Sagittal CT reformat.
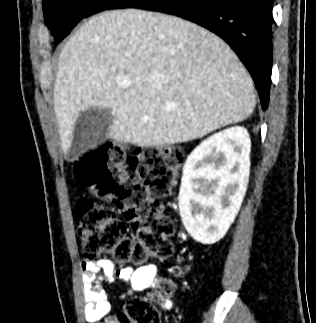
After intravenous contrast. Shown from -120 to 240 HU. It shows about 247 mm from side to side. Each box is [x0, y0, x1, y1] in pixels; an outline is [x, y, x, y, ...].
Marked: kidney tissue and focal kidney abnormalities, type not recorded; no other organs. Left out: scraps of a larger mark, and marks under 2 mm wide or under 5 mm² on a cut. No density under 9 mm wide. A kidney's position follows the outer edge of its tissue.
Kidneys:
Right kidney tissue: [177, 125, 253, 245].
The right kidney shows no marked focal lesion here.